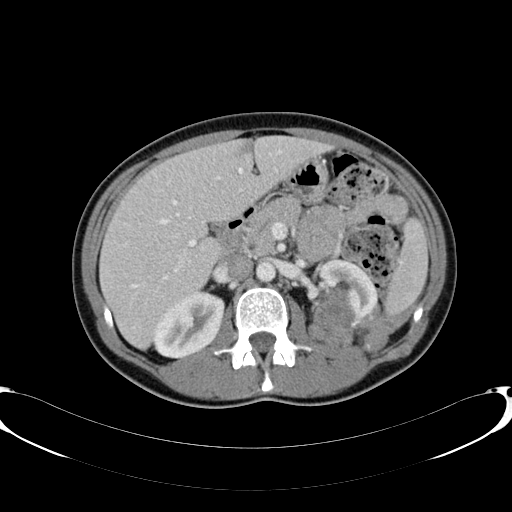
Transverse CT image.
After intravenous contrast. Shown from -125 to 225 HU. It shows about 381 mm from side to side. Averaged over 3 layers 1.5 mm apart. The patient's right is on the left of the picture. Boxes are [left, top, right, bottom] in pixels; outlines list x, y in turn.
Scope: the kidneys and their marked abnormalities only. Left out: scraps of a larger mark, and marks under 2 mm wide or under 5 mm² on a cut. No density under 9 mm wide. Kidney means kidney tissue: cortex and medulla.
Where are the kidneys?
Right kidney tissue: [154, 291, 226, 360], at the level of its upper pole. Left kidney tissue: outline [328, 261, 349, 262, 364, 272, 372, 282, 375, 293, 377, 294, 377, 301, 375, 303, 376, 307, 368, 316, 365, 316, 363, 321, 359, 324, 353, 324, 355, 318, 354, 310, 348, 299, 348, 295, 344, 291, 330, 290, 321, 278, 321, 269, 325, 262].
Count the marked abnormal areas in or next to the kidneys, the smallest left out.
One.
Focal abnormality of the left kidney, 77 mm, outline [330, 290, 345, 291, 348, 294, 348, 298, 354, 309, 354, 324, 358, 324, 361, 322, 364, 316, 367, 316, 379, 305, 382, 314, 390, 312, 396, 316, 398, 314, 400, 315, 403, 313, 411, 315, 405, 323, 389, 336, 389, 341, 386, 343, 385, 346, 377, 351, 365, 352, 362, 350, 361, 346, 358, 343, 358, 336, 356, 334, 354, 335, 354, 341, 350, 347, 341, 349, 335, 347, 332, 348, 326, 341, 322, 341, 320, 339, 312, 337, 309, 334, 309, 325, 314, 318, 316, 308, 321, 302, 322, 295]; mean about 60 HU, darker than the nearby kidney tissue (about 140 HU).
No focal abnormality is recorded in the right kidney on this cut.